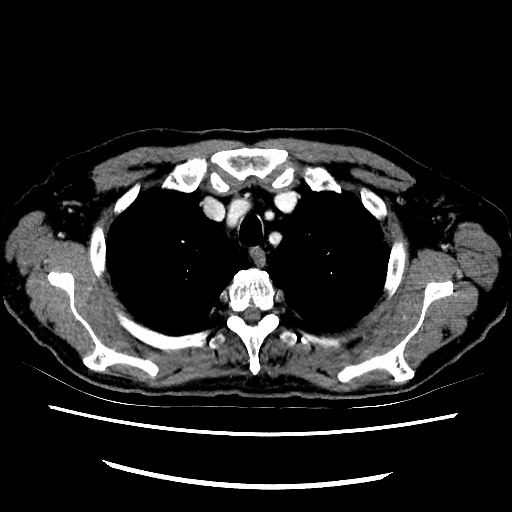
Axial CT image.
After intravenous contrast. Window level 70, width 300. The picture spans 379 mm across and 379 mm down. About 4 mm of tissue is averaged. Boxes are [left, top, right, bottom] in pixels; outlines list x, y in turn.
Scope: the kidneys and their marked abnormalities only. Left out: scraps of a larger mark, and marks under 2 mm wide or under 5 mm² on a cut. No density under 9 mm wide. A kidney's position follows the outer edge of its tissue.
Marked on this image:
This slice is about 24 cm above the level of the kidneys and shows no kidney.